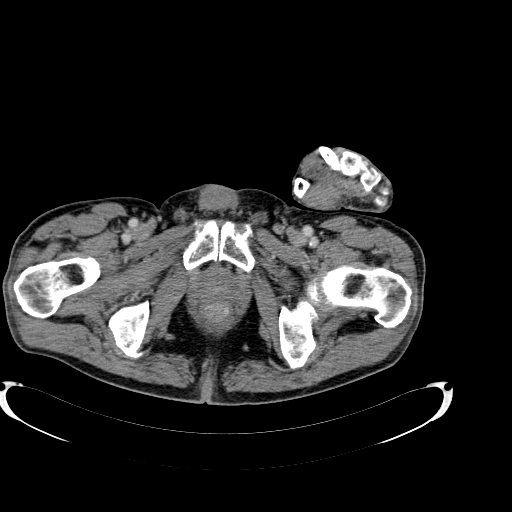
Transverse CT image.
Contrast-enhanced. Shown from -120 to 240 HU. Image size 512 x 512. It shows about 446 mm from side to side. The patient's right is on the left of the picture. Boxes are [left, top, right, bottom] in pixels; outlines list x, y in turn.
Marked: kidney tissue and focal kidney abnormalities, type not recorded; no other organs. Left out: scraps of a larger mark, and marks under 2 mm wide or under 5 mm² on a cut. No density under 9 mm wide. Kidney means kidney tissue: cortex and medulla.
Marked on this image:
No kidney is on this slice, which lies about 19 cm below the level of the kidneys.